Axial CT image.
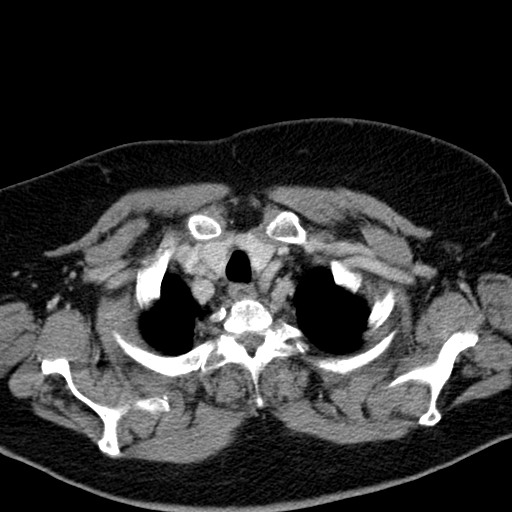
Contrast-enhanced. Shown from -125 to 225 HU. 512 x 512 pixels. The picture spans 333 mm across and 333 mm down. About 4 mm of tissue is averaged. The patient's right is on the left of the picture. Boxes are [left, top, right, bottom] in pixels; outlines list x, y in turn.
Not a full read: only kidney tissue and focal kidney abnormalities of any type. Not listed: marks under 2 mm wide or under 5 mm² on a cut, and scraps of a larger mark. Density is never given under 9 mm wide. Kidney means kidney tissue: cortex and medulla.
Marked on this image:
This slice is roughly 23 cm above the level of the kidneys and shows no kidney.